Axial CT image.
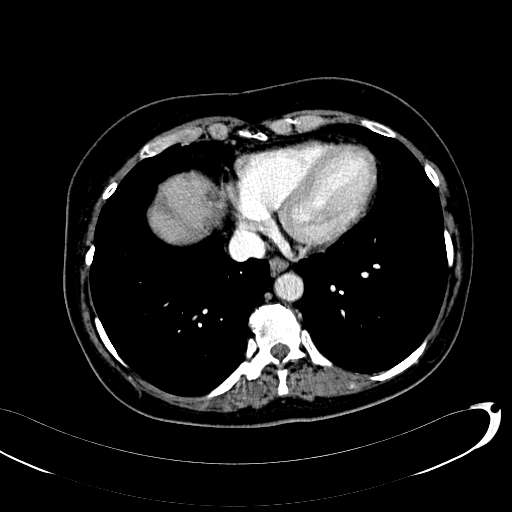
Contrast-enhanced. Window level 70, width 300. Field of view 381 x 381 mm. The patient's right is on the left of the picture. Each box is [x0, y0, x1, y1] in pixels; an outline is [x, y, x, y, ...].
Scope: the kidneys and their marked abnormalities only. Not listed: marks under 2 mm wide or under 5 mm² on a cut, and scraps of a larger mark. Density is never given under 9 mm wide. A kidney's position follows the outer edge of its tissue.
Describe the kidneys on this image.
This slice is about 9 cm above the level of the kidneys and shows no kidney.